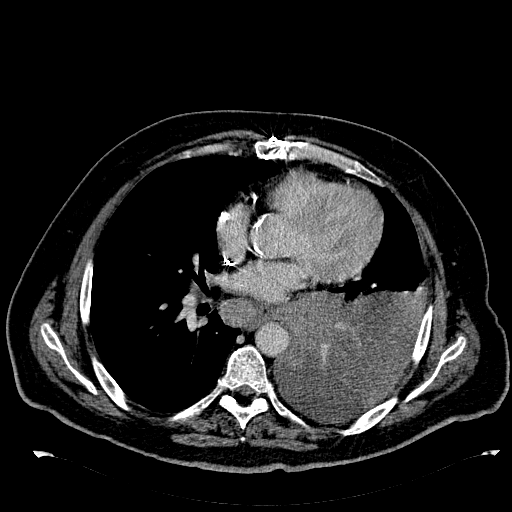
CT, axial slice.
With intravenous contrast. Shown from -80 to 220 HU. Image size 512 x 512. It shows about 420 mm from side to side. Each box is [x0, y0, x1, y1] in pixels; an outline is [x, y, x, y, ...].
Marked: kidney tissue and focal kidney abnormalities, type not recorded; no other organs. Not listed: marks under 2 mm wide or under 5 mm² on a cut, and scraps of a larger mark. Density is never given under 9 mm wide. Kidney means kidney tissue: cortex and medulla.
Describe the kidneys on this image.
The slice lies above the level of the kidneys, by roughly 14 cm; no kidney tissue is cut.